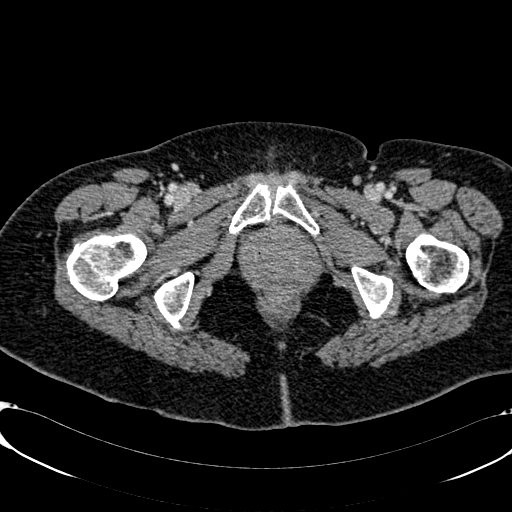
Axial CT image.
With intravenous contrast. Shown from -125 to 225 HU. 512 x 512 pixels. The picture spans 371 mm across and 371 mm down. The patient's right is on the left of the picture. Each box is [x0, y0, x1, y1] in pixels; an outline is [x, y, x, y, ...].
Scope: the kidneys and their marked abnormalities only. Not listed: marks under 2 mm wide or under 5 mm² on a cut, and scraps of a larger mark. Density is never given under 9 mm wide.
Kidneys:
No kidney is on this slice, which lies roughly 20 cm below the level of the kidneys.